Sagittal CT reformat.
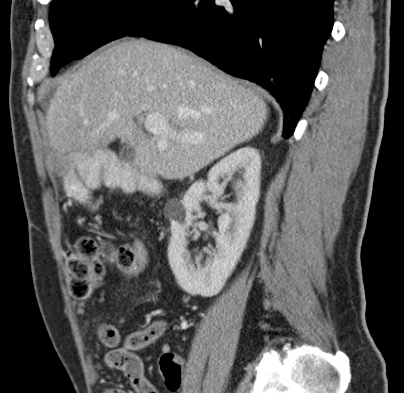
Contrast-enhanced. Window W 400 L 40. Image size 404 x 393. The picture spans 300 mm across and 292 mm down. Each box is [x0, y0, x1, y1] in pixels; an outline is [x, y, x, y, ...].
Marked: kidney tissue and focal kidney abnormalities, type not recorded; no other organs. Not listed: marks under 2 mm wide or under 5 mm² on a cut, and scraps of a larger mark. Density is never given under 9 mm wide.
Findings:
Right kidney tissue: outline [243, 147, 251, 147, 256, 149, 261, 157, 259, 196, 256, 205, 256, 216, 254, 223, 250, 230, 249, 236, 239, 258, 239, 261, 219, 293, 211, 297, 188, 294, 178, 283, 168, 262, 168, 243, 171, 234, 170, 219, 181, 224, 183, 224, 185, 222, 186, 217, 186, 210, 182, 204, 177, 200, 179, 197, 183, 197, 197, 181, 205, 179, 212, 166, 223, 158, 230, 155, 236, 149].
- The right kidney has an abnormality of 21 by 16 mm, anterior interpolar region, outline [173, 198, 176, 198, 182, 203, 186, 209, 186, 220, 184, 224, 180, 224, 170, 218, 166, 218, 164, 215, 165, 203, 168, 200]; average density 10 HU, near water density.